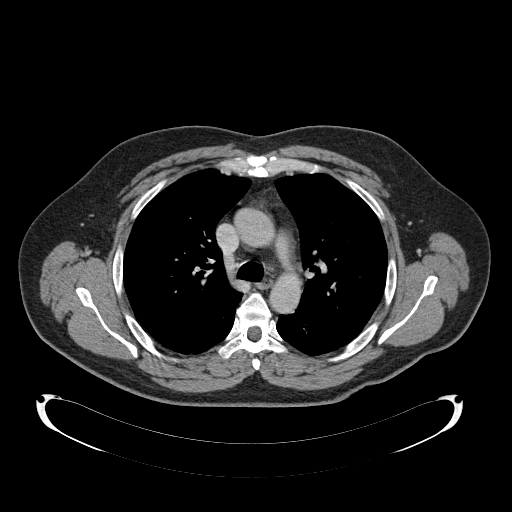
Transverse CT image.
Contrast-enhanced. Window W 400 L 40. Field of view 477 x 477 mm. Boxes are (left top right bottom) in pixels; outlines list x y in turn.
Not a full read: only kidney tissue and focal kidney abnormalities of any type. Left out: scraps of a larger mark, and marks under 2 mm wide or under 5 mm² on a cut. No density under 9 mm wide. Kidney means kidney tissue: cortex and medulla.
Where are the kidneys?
The slice lies above the level of the kidneys, by roughly 18 cm; no kidney tissue is cut.
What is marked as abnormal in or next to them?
None.